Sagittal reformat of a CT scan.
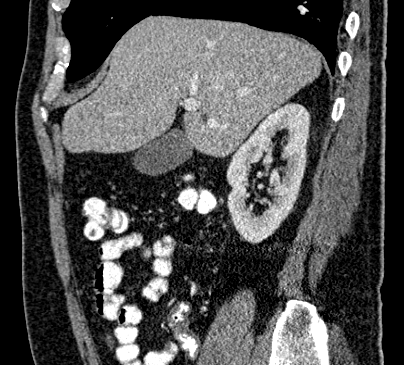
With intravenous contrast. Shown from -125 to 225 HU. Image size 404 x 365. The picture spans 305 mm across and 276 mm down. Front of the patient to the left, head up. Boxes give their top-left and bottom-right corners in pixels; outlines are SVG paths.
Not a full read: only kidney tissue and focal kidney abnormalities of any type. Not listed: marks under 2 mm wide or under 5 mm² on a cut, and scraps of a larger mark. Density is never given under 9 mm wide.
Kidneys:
Right kidney x1=224 y1=102 x2=312 y2=246.
No focal abnormality is marked in the right kidney on this image.